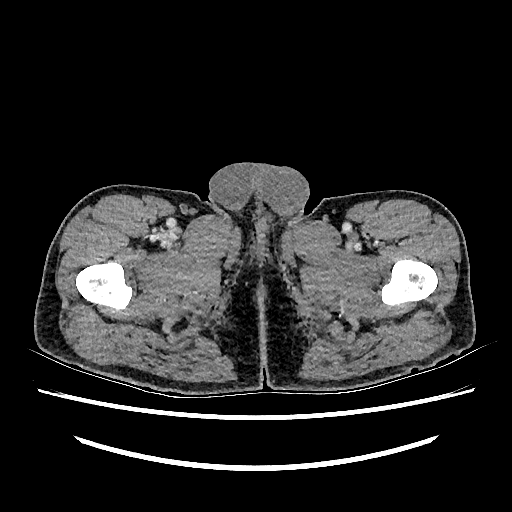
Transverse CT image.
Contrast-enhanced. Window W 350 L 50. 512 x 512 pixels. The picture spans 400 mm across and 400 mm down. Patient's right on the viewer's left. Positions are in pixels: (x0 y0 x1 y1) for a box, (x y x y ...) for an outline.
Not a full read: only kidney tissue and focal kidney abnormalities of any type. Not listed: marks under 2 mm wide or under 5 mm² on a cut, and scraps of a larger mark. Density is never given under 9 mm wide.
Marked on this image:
No kidney is on this slice, which lies roughly 24 cm below the level of the kidneys.